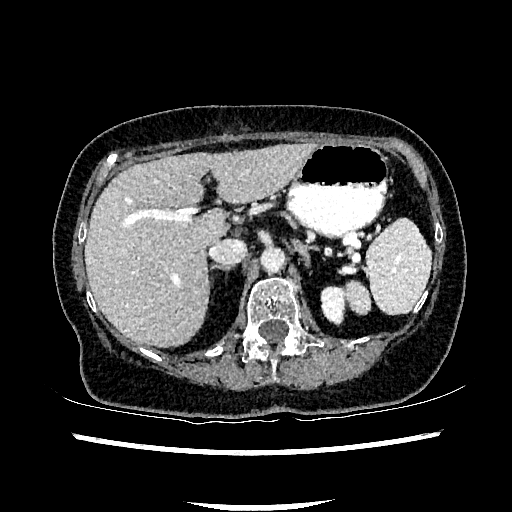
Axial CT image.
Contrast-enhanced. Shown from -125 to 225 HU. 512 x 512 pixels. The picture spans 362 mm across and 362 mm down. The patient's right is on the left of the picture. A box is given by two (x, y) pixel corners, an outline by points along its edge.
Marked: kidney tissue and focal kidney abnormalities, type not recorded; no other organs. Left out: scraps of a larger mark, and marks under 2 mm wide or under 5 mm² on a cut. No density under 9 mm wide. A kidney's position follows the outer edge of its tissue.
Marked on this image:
This cut lies at the very end of the right kidney. The left renal parenchyma is at (320, 285)-(346, 325); the slice crosses its upper pole.
No focal abnormality is marked in the left kidney on this image.